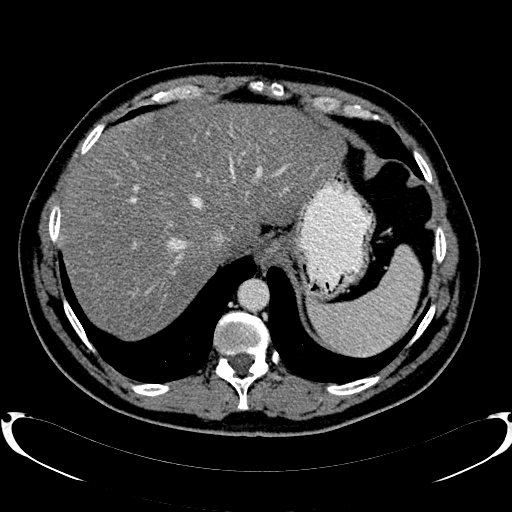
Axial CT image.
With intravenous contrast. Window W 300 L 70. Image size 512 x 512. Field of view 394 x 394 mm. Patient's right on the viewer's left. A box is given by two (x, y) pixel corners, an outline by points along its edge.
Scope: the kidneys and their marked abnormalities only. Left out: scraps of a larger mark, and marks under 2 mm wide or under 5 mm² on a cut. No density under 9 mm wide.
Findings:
No kidney is on this slice, which lies about 4 cm above the level of the kidneys.